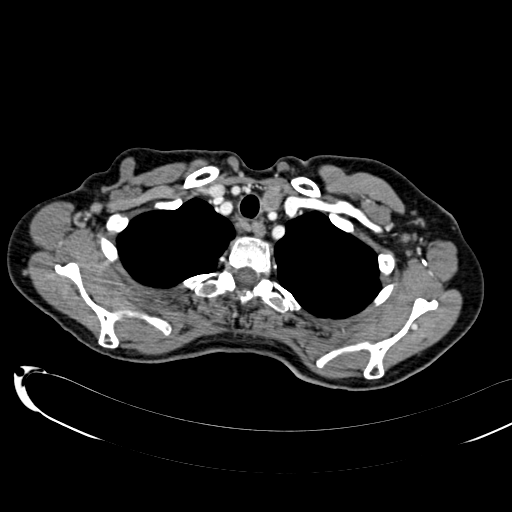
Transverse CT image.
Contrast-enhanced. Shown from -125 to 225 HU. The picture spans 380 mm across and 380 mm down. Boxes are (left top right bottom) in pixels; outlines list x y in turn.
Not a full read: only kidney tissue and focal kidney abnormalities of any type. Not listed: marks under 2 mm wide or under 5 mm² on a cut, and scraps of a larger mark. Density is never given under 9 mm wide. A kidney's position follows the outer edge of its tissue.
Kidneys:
No kidney is on this slice, which lies about 21 cm above the level of the kidneys.